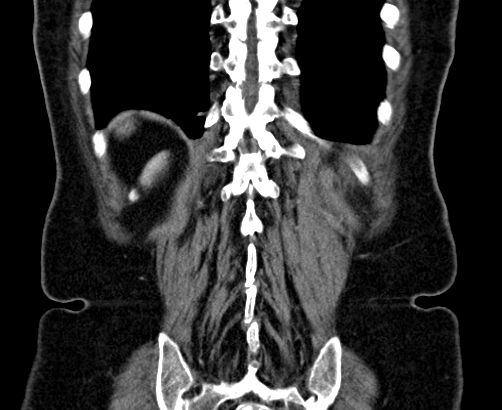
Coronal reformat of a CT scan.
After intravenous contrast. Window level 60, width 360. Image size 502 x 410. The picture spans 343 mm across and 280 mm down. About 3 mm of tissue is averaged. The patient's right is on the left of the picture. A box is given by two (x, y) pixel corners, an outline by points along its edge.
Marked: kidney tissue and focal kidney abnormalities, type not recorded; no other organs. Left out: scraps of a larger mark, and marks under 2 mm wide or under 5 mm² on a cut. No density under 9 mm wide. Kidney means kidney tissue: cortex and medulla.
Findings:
The right renal parenchyma is at (138, 150)-(170, 189). No left kidney on this image.
No abnormality is recorded in the right kidney on this cut.